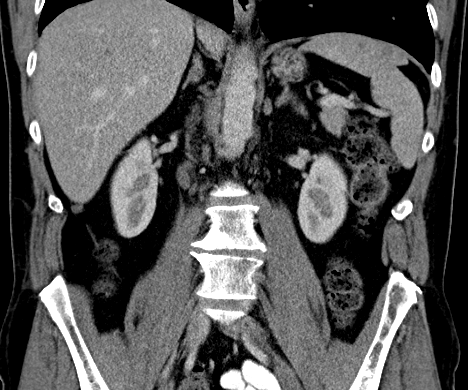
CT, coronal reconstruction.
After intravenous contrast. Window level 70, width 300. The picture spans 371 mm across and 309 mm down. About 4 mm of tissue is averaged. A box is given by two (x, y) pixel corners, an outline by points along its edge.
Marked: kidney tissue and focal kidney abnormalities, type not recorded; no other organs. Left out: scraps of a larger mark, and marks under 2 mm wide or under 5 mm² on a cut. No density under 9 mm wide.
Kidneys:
The right renal parenchyma is at (108, 138)-(161, 240). The left renal parenchyma is at (295, 153)-(350, 245).
No focal abnormality is marked in either kidney on this image.